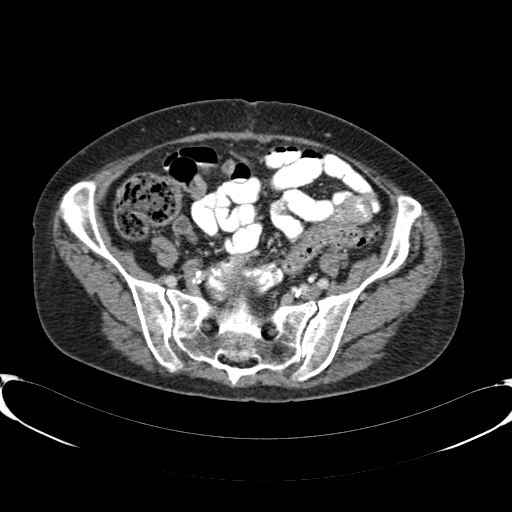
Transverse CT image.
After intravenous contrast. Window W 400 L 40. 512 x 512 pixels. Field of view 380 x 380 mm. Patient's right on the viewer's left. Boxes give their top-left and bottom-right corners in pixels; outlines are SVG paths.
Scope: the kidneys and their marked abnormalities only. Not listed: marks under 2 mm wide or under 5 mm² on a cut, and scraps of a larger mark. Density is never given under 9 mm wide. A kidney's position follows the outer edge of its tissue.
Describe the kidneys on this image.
The slice lies below the level of the kidney, by about 4 cm; no kidney tissue is cut.